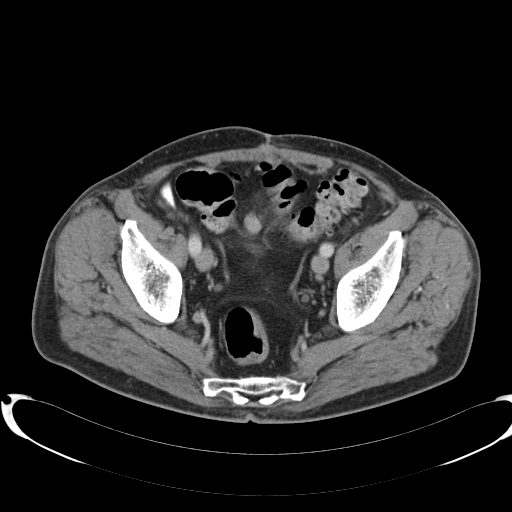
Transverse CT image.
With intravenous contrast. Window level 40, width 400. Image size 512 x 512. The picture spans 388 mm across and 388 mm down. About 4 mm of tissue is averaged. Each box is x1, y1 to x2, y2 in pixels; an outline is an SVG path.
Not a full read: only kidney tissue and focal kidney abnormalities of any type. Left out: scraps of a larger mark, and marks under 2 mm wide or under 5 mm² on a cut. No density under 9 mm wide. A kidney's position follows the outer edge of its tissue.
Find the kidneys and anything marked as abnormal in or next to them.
This slice is about 11 cm below the level of the kidneys and shows no kidney.